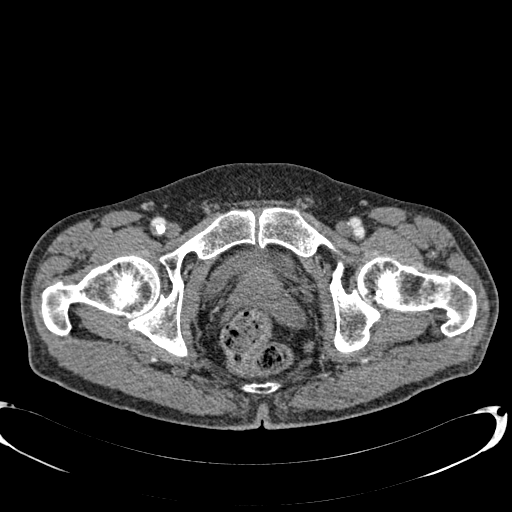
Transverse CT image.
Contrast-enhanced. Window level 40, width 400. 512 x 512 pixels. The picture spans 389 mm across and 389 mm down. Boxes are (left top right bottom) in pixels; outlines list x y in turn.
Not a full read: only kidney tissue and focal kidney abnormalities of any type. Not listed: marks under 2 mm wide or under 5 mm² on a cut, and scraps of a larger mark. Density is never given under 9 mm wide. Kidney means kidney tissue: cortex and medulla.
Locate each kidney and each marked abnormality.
No kidney is on this slice, which lies roughly 18 cm below the level of the kidney.